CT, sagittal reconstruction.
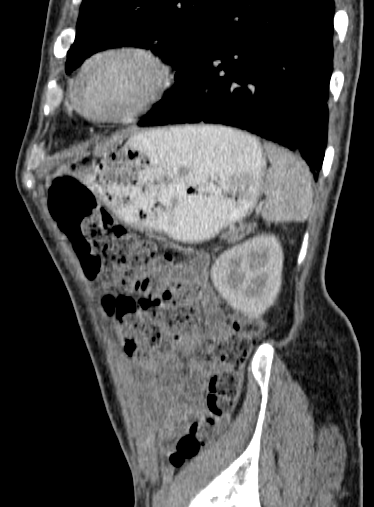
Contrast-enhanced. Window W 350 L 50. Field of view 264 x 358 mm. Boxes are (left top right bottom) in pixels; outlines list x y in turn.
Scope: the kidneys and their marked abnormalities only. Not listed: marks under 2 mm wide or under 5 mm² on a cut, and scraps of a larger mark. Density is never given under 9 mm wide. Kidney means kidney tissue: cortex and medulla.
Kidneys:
Left kidney tissue: outline (263 233 273 233 278 238 282 246 282 251 285 257 281 273 282 291 276 301 262 314 241 314 239 310 237 310 234 306 226 301 225 298 212 284 212 266 216 262 221 253 227 252 238 244 250 240).
The left kidney shows no marked focal abnormality here.